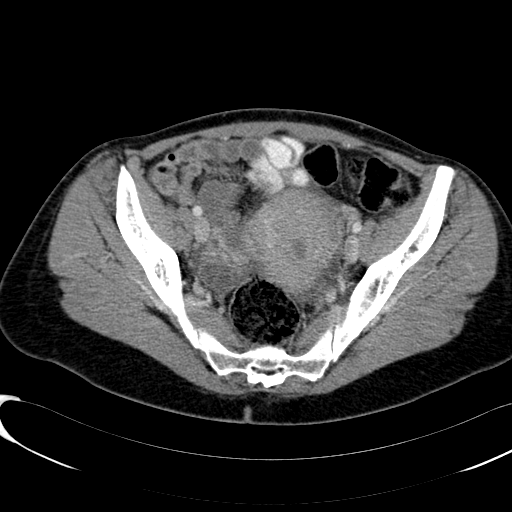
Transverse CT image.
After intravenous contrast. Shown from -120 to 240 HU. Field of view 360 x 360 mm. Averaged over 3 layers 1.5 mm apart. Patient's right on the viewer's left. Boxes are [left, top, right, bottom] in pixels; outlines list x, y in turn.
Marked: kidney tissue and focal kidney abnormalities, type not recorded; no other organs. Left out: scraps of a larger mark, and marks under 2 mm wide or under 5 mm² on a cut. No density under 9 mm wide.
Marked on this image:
This slice is roughly 10 cm below the level of the kidneys and shows no kidney.